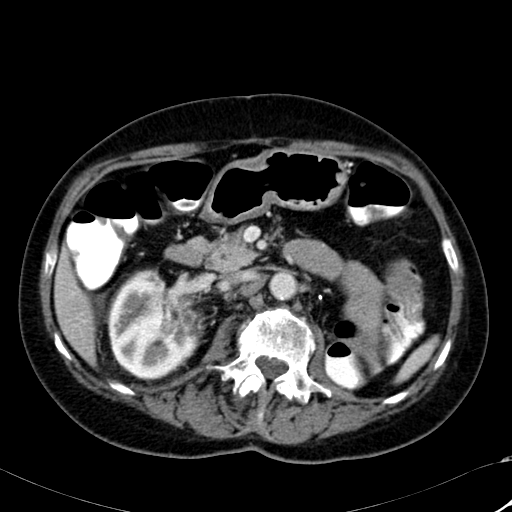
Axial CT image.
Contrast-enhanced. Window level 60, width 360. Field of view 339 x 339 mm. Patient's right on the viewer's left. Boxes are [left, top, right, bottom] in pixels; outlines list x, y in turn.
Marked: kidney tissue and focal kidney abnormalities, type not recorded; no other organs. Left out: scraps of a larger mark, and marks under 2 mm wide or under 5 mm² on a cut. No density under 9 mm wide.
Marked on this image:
Right kidney tissue: outline [146, 272, 154, 273, 160, 277, 165, 286, 167, 294, 180, 294, 185, 297, 179, 299, 165, 300, 166, 302, 181, 302, 167, 303, 165, 305, 164, 324, 167, 326, 182, 318, 188, 323, 198, 321, 197, 329, 200, 337, 199, 345, 186, 360, 182, 361, 175, 368, 167, 373, 156, 378, 140, 378, 132, 374, 120, 363, 113, 351, 112, 339, 110, 335, 110, 318, 112, 314, 112, 306, 120, 291, 132, 278], at the level of its interpolar region. The left kidney is absent.
| Finding | Site and notes | Size | Density | Location |
|---|---|---|---|---|
| lesion, right kidney | medial part | 0.8 x 0.7 cm | - | [183, 312, 196, 324] |